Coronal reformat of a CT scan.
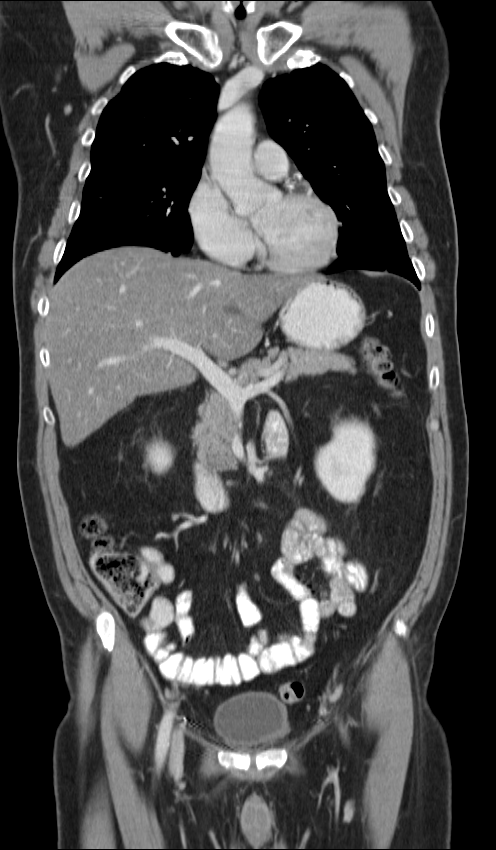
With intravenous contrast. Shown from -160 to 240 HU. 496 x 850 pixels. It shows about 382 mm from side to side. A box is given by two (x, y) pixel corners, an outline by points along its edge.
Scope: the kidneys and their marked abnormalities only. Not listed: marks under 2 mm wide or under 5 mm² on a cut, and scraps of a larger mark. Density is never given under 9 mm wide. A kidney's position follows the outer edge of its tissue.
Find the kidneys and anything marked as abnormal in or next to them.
The right renal parenchyma is at (147, 442)-(174, 474). Left kidney (314, 423)-(375, 503).
No focal abnormality is marked in either kidney on this image.